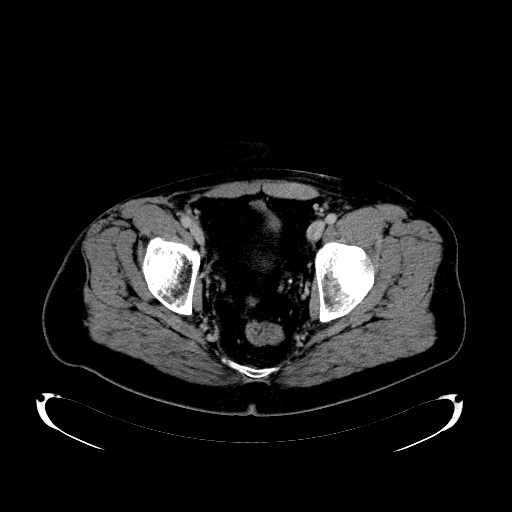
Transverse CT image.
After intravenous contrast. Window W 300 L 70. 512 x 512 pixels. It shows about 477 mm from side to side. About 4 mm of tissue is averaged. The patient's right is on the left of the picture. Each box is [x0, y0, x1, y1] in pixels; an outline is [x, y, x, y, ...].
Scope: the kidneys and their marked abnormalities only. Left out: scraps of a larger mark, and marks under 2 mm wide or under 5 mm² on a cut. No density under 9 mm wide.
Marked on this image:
The slice lies below the level of the kidneys, by roughly 18 cm; no kidney tissue is cut.